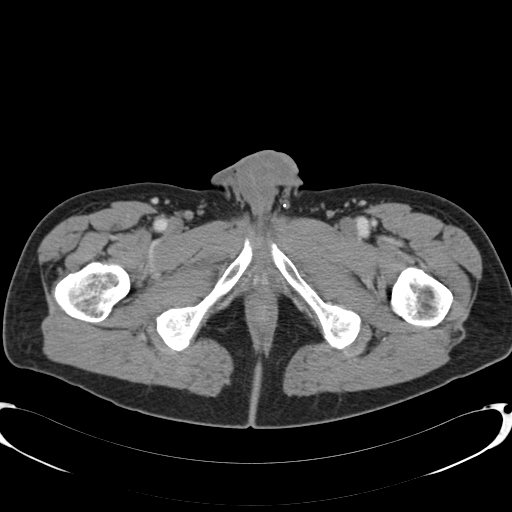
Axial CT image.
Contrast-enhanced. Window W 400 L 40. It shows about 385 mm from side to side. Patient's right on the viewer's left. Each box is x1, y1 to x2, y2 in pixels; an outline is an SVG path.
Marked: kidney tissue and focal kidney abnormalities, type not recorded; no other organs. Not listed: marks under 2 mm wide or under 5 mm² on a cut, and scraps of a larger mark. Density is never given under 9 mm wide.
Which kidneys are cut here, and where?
The slice lies below the level of the kidneys, by about 21 cm; no kidney tissue is cut.
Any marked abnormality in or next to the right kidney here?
No.
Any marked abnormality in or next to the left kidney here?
No.